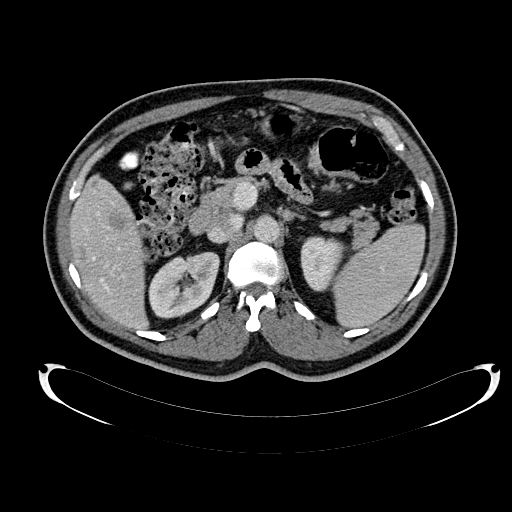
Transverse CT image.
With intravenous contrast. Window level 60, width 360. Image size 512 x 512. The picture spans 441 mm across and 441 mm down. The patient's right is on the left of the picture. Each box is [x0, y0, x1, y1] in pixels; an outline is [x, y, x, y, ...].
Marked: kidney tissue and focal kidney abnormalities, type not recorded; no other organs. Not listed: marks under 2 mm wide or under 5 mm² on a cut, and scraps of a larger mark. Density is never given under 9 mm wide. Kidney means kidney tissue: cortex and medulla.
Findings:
Right kidney tissue: [148, 250, 221, 320]. The left renal parenchyma is at [299, 236, 345, 293], at the level of its upper pole.
No focal abnormality is marked in either kidney on this image.